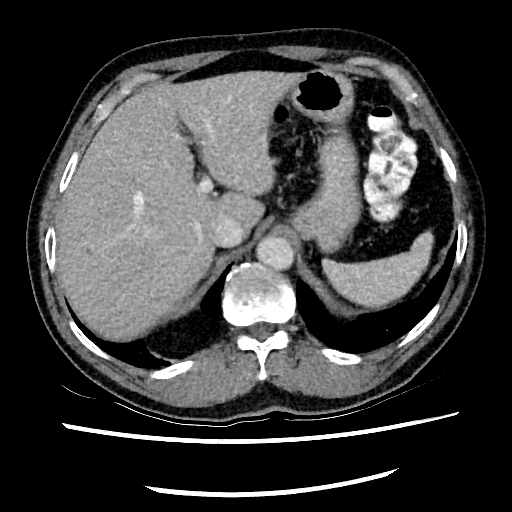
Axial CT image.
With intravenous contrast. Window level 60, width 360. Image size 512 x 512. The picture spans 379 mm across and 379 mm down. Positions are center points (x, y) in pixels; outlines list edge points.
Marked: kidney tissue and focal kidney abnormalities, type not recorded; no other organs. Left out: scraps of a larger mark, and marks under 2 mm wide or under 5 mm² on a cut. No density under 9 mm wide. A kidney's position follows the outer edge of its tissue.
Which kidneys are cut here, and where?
No kidney is on this slice, which lies roughly 3 cm above the level of the kidneys.
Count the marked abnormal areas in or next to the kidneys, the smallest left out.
None.